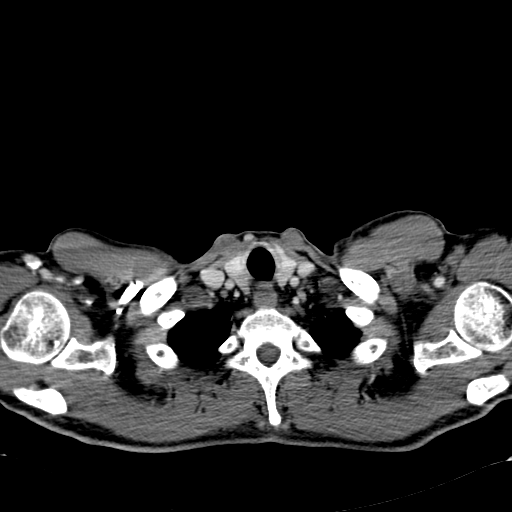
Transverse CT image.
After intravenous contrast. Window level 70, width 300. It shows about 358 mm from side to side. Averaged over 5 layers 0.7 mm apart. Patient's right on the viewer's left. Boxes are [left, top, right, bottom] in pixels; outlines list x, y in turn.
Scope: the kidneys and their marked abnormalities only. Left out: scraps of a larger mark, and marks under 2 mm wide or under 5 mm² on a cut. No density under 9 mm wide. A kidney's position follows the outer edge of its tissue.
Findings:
This slice is about 27 cm above the level of the kidney and shows no kidney.